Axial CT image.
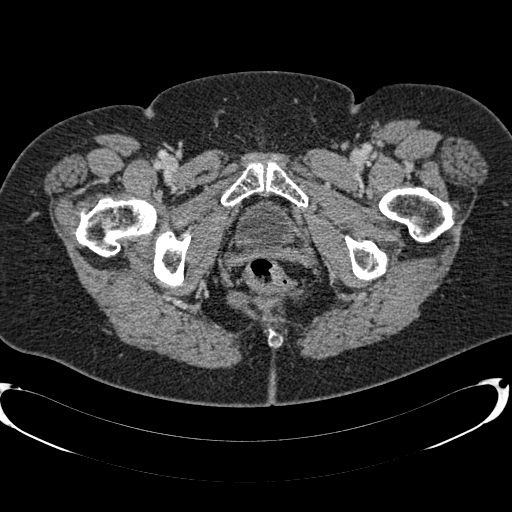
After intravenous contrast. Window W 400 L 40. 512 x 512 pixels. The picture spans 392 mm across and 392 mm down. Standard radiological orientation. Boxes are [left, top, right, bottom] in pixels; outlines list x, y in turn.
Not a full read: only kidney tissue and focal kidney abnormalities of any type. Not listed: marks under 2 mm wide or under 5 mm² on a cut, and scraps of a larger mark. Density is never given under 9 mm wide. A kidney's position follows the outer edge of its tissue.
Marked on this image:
No kidney is on this slice, which lies roughly 18 cm below the level of the kidneys.